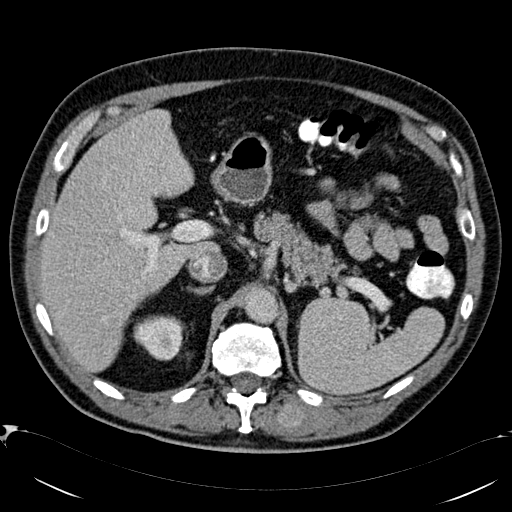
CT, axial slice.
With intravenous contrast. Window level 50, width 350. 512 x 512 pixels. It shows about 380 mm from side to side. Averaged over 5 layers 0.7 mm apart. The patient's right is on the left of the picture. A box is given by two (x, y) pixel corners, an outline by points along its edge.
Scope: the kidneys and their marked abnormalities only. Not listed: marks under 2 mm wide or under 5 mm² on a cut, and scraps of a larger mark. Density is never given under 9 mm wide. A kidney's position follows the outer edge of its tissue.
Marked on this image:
Right kidney (133, 315)-(184, 360); the slice crosses its upper third. No left kidney on this image.
The right kidney shows no marked lesion here.